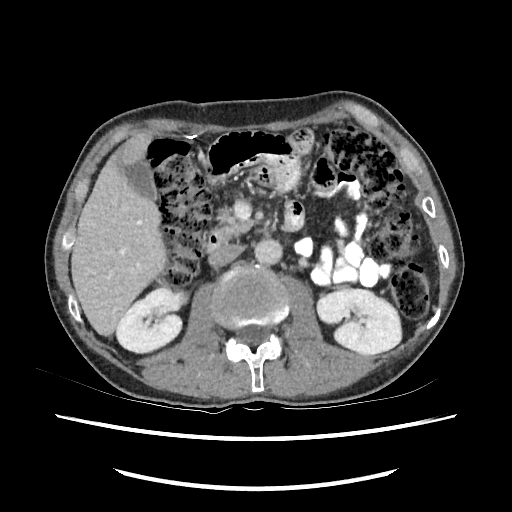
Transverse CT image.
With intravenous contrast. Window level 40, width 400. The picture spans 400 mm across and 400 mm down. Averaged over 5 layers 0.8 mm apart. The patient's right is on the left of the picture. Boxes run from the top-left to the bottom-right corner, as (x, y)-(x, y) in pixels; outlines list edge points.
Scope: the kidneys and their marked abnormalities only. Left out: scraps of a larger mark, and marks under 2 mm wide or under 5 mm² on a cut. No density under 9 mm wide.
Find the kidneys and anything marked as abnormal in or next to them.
The right renal parenchyma is at (114, 285)-(185, 355). Left kidney tissue: (315, 287)-(403, 356).
No focal lesion is recorded in either kidney on this cut.